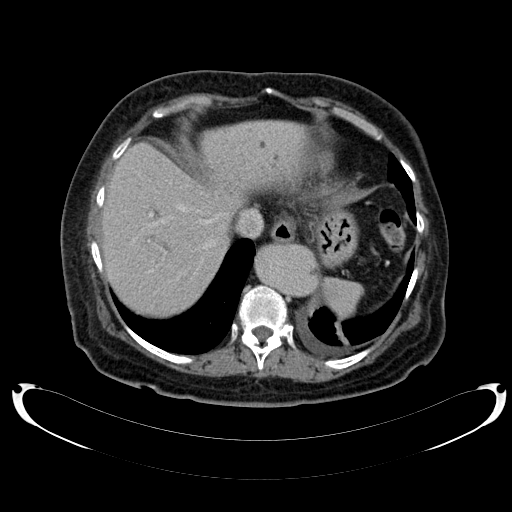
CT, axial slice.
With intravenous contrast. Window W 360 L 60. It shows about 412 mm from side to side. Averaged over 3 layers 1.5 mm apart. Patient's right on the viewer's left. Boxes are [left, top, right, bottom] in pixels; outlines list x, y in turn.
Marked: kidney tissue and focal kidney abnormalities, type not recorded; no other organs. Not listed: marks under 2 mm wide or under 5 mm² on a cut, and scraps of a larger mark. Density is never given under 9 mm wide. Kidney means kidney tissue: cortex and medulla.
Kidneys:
This slice is roughly 4 cm above the level of the kidneys and shows no kidney.